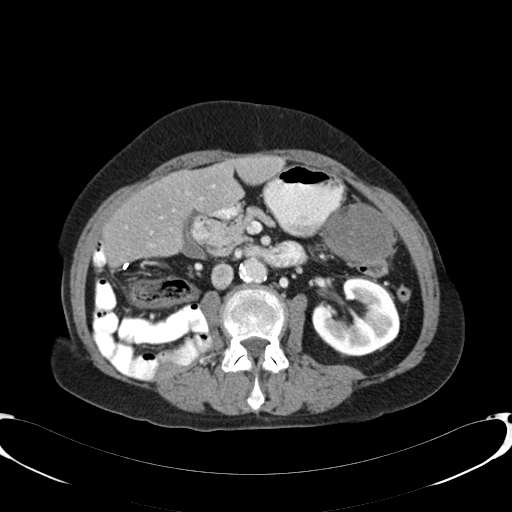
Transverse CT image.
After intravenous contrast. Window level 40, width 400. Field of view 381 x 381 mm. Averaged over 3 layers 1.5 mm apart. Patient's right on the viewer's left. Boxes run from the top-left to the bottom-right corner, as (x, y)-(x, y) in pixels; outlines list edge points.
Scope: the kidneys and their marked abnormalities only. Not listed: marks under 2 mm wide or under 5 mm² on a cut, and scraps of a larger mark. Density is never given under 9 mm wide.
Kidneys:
The right renal fossa holds no kidney. The left renal parenchyma is at (311, 276)-(402, 357), at the level of its interpolar region.
The left kidney shows no marked focal lesion here.